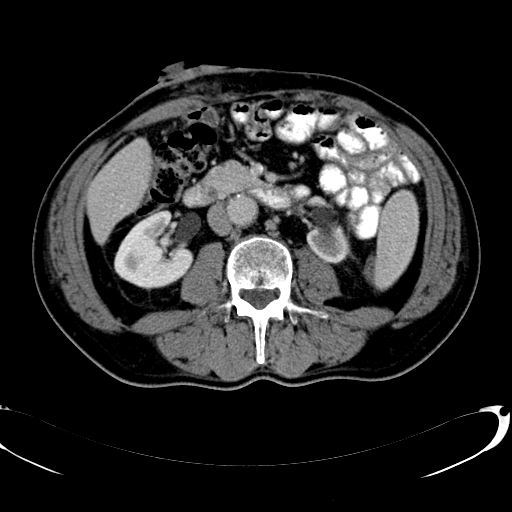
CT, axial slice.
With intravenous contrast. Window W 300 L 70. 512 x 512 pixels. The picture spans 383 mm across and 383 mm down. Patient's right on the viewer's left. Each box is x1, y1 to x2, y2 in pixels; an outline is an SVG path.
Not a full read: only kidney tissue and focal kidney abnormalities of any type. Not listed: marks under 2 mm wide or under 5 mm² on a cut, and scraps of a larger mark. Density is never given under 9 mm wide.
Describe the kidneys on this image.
The right renal parenchyma is at x1=113 y1=209 x2=195 y2=291, at the level of its mid portion. Left kidney tissue: x1=304 y1=224 x2=351 y2=265, cut through its upper pole.
No focal lesion is recorded in either kidney on this cut.